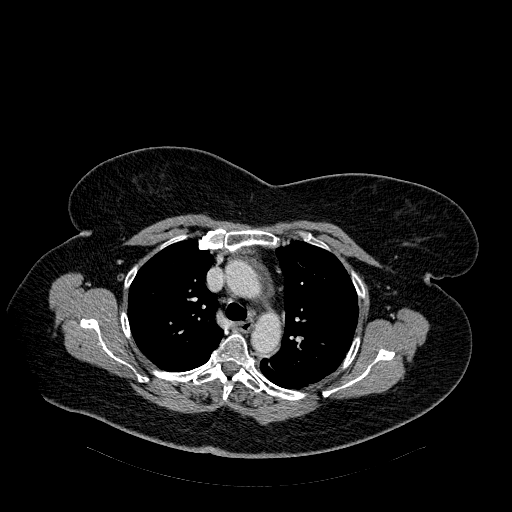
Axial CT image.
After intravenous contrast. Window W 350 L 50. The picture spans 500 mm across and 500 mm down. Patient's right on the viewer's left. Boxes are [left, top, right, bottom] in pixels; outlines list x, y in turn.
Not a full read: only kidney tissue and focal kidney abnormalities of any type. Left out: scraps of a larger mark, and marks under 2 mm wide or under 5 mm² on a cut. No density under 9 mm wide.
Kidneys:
This slice is about 18 cm above the level of the kidneys and shows no kidney.